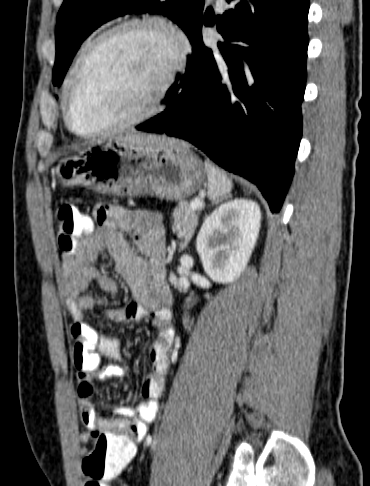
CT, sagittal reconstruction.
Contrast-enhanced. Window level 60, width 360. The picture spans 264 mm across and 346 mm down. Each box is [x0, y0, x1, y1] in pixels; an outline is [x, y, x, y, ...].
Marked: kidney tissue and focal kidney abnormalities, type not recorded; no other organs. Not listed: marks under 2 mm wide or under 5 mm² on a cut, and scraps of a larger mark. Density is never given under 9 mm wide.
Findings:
Left kidney tissue: [194, 196, 263, 286].
No lesion is recorded in the left kidney on this cut.